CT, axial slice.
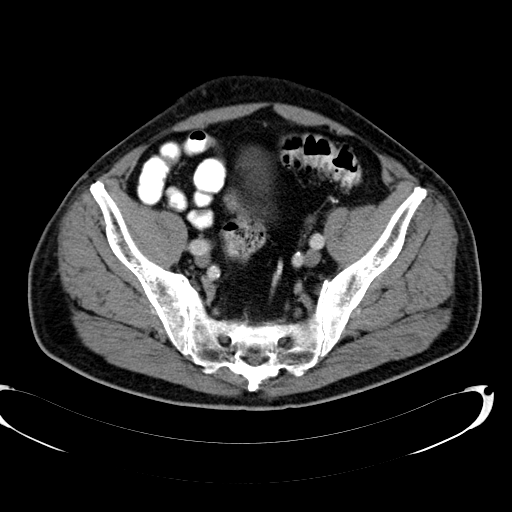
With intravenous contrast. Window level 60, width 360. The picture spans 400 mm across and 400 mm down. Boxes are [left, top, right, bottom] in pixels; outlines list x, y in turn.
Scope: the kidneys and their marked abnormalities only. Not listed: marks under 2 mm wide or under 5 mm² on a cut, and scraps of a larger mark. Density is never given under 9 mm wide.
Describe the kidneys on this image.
This slice is roughly 10 cm below the level of the kidney and shows no kidney.